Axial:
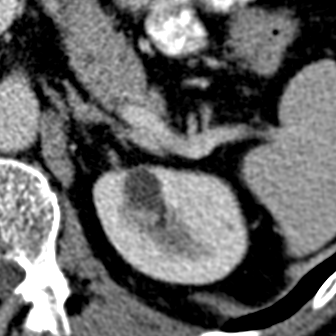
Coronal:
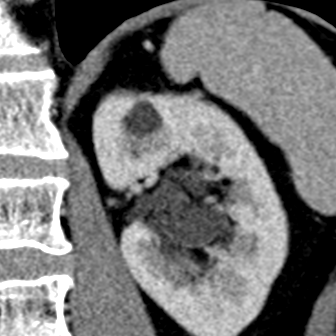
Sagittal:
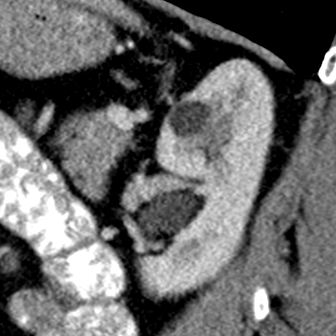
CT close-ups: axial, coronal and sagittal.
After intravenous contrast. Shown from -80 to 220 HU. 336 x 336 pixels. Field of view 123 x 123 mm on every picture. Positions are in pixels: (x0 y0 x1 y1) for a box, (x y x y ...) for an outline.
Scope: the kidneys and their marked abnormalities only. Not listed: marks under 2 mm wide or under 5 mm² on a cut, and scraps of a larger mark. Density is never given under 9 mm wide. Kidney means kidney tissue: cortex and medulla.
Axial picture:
Left kidney tissue: outline (150 168 172 169 180 173 212 175 214 178 222 181 233 192 235 201 238 203 240 215 244 221 246 247 244 254 233 270 221 279 218 279 216 282 205 284 172 283 164 279 157 279 155 277 151 277 148 273 140 271 139 268 131 266 131 264 115 249 113 242 109 239 107 231 104 229 102 221 98 217 93 201 93 188 103 175 114 170 132 169 133 173 127 179 127 190 131 202 136 206 156 207 161 203 162 197 157 180 149 171); the slice crosses its upper pole.
The left kidney has a lesion of 16 x 13 mm, anteromedial part, at (125 168 164 209); attenuation near 5 HU, close to water in density, lower than the kidney tissue beside it (about 110 HU).
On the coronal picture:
Left kidney tissue: outline (113 93 134 93 142 98 147 95 155 94 188 95 216 105 240 128 260 157 270 177 283 211 287 224 288 246 283 266 272 284 262 309 255 319 236 335 192 335 154 301 142 288 136 279 127 257 122 252 122 238 124 230 132 224 140 221 157 221 162 218 167 210 173 207 192 205 196 201 197 197 190 194 183 187 183 183 187 175 192 170 205 169 207 167 198 162 191 155 183 153 172 158 160 167 155 174 142 180 134 187 121 190 111 186 99 167 98 159 93 147 93 118 100 103 107 96).
The left kidney has a lesion of 13 x 12 mm, medial upper pole, at (124 99 162 137). Lesion of the left kidney, at point (195, 240); drawn on only a few slices.
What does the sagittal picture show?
Left kidney tissue: outline (234 58 244 58 258 68 268 80 272 91 272 134 255 200 232 253 211 278 194 289 177 294 151 293 146 290 141 279 140 257 144 254 160 253 168 250 184 225 195 215 201 199 201 192 196 187 193 180 174 175 158 161 157 146 159 135 167 120 170 121 172 129 178 135 187 135 199 128 208 115 210 109 199 102 189 101 188 97 208 75 215 72 224 63).
16 x 12 mm lesion of the left kidney, anterior upper pole, at (168 99 212 138).
The lesion at (125 168 164 209) (axial), (124 99 162 137) (coronal) and (168 99 212 138) (sagittal) is one and the same: left kidney, anteromedial upper pole, 13 x 15 x 13 mm (transverse x AP x craniocaudal).